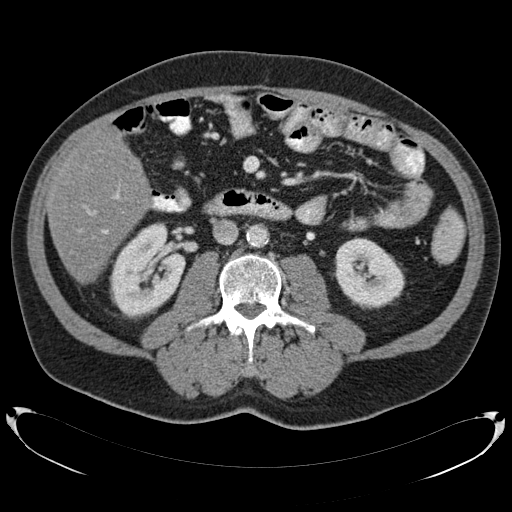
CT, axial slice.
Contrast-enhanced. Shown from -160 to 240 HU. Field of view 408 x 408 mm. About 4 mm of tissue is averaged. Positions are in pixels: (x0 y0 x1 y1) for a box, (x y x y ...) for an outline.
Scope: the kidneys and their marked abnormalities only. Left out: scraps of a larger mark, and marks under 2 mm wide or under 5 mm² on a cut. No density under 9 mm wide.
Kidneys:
Right kidney (111 223 188 319). Left kidney tissue: (334 236 407 308); the slice crosses its lower pole.
No focal abnormality is marked in either kidney on this image.